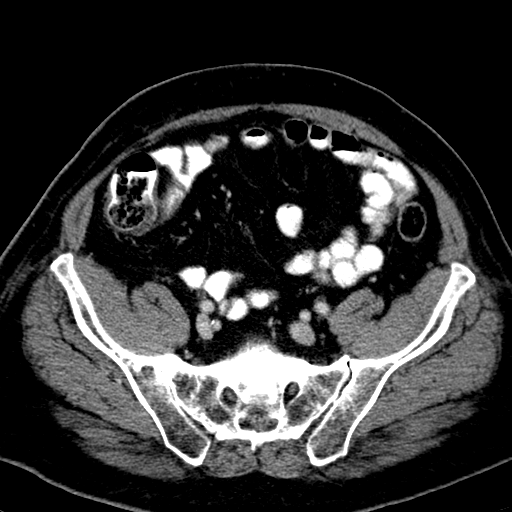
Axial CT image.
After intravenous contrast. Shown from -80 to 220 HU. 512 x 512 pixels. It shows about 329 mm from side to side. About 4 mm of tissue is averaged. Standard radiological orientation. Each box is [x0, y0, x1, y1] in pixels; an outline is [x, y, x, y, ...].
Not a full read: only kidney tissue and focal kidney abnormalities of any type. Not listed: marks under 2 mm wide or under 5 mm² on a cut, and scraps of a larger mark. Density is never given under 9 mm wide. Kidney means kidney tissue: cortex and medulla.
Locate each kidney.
This slice is about 7 cm below the level of the kidneys and shows no kidney.
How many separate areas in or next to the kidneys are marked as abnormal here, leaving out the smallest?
None.